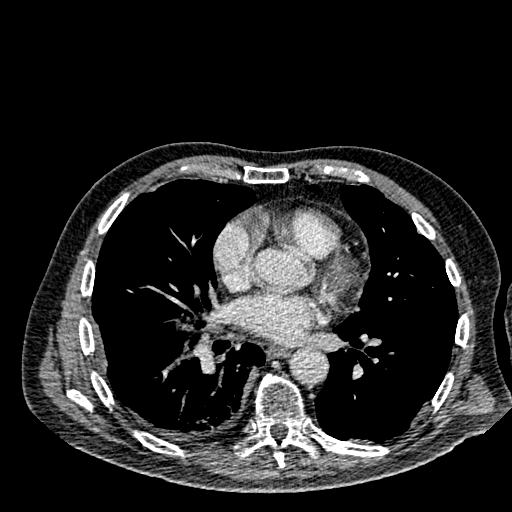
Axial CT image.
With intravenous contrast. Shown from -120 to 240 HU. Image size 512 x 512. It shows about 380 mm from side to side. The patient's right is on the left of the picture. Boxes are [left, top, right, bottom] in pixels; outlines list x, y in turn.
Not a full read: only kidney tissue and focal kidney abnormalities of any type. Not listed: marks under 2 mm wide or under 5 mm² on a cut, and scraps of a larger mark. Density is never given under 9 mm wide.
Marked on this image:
No kidney is on this slice, which lies about 12 cm above the level of the kidney.